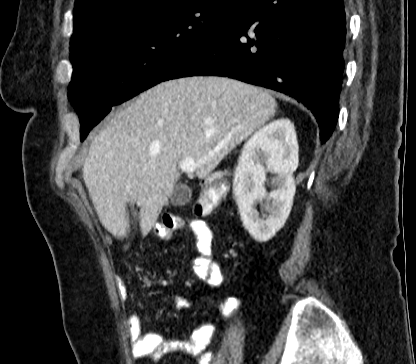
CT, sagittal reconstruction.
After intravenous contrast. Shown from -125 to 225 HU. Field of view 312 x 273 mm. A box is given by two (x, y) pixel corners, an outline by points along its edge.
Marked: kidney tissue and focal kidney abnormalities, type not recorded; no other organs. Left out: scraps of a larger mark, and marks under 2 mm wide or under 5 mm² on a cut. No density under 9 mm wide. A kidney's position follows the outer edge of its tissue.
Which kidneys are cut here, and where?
Right kidney tissue: (230, 117)-(301, 244).
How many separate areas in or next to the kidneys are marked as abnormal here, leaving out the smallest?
None.
The right kidney shows no marked lesion here.